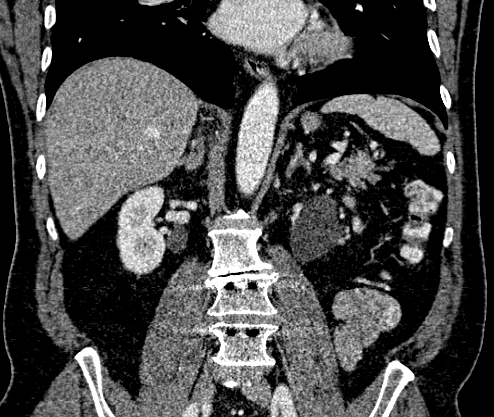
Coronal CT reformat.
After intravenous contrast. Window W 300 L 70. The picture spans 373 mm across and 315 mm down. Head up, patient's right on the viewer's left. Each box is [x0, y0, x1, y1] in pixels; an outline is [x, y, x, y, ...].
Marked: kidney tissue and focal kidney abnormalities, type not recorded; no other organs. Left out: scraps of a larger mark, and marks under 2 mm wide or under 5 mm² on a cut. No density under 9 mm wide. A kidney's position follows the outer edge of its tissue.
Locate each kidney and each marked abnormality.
Right kidney tissue: outline [152, 187, 156, 187, 163, 191, 163, 204, 153, 220, 155, 222, 155, 229, 163, 235, 166, 248, 164, 254, 160, 259, 160, 263, 155, 269, 147, 275, 137, 275, 133, 273, 123, 262, 124, 259, 121, 256, 121, 251, 118, 248, 118, 214, 125, 202, 137, 191]. Left kidney tissue: [350, 215, 365, 235].
No abnormality is recorded in either kidney on this cut.